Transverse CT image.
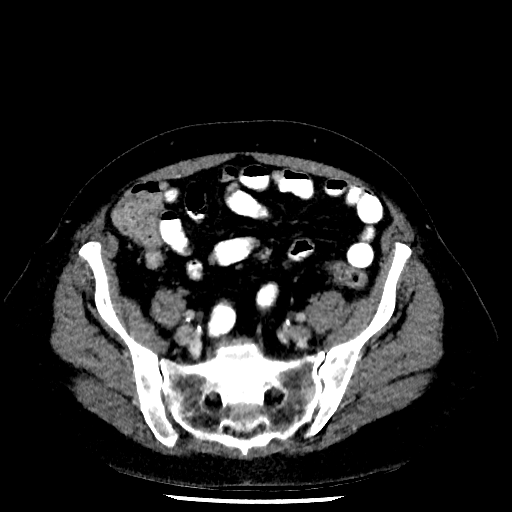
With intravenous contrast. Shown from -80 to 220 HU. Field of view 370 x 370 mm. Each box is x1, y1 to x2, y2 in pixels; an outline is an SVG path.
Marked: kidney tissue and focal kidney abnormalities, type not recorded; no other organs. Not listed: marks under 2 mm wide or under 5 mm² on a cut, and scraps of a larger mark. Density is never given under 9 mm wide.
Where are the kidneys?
This slice is roughly 6 cm below the level of the kidneys and shows no kidney.
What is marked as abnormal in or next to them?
None.